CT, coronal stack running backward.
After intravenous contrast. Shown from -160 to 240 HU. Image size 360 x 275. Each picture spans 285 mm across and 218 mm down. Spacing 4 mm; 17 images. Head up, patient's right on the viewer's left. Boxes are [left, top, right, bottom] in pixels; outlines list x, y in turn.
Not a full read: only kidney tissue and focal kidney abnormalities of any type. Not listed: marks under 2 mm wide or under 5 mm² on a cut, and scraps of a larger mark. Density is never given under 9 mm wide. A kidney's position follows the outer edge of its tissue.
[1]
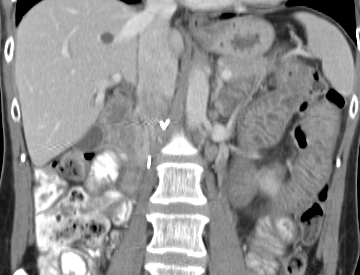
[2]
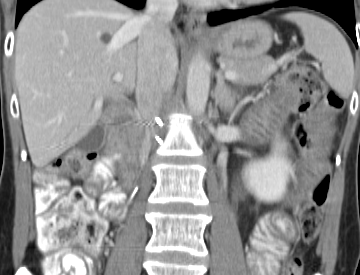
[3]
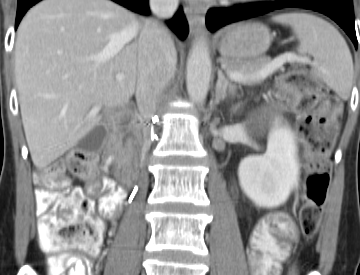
The left kidney comes into view on image 1. On image 1, left kidney [260, 172, 277, 193]. Images 1 to 3: no lesion recorded.
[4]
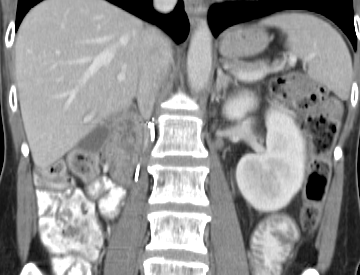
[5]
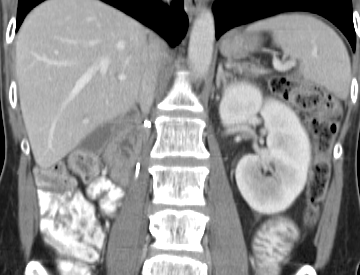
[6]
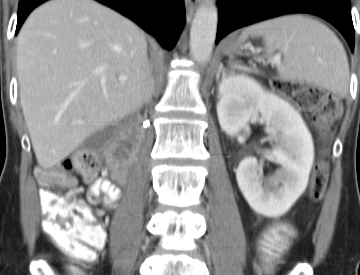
Images 4 to 6: no lesion recorded.
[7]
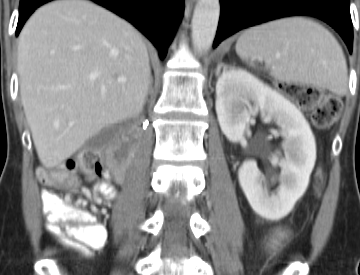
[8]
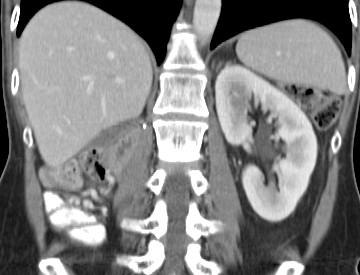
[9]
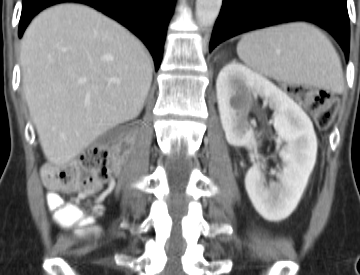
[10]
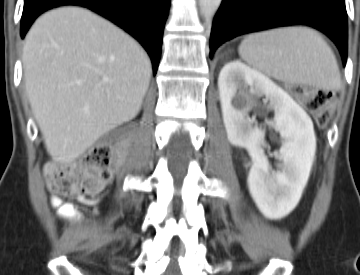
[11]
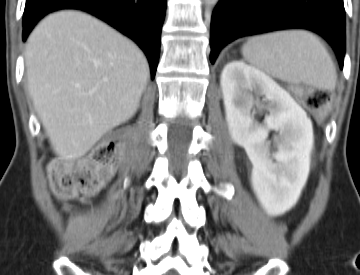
On image 10, left kidney [216, 59, 318, 221]. Lesion of the left kidney, medial upper third, 1.3 x 1.2 cm, on images 8 to 11, widest on image 9 at [229, 93, 247, 111]; mean about 30 HU, darker than the nearby kidney tissue (about 85 HU).
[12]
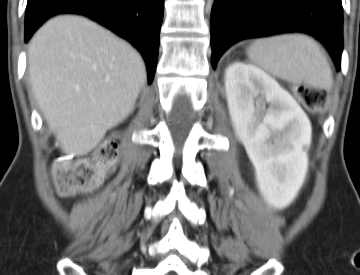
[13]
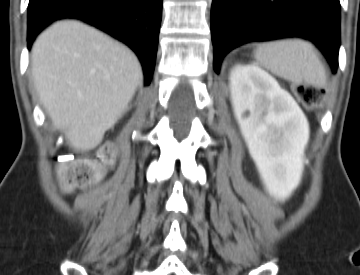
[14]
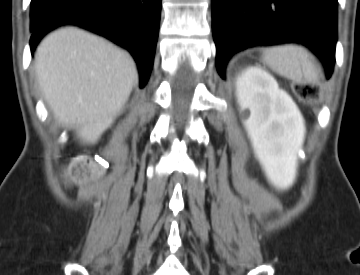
Image 12: left kidney [222, 60, 313, 211]. 0.6 x 0.6 cm lesion of the left kidney, posterolateral part, at the junction of the lower third and middle third, seen on image 12, [301, 143, 310, 153]. The left kidney has a lesion of 1.0 x 0.8 cm, posteromedial part, at the junction of the middle third and upper third, on images 13 to 14, widest on image 14 at [239, 107, 251, 122].
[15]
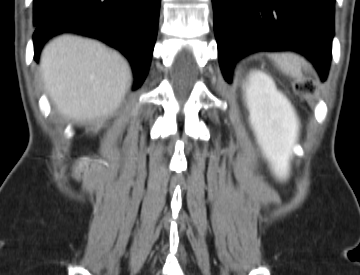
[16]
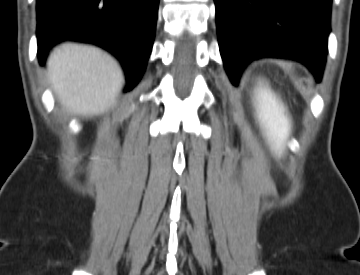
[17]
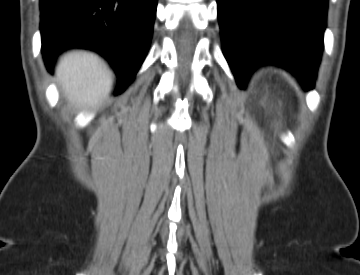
On image 15, left kidney [243, 70, 301, 180]. Left kidney: last seen on image 16.
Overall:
There is no right kidney.
Left kidney: about 13 cm long, about 220 mL of kidney tissue, three marked lesions.